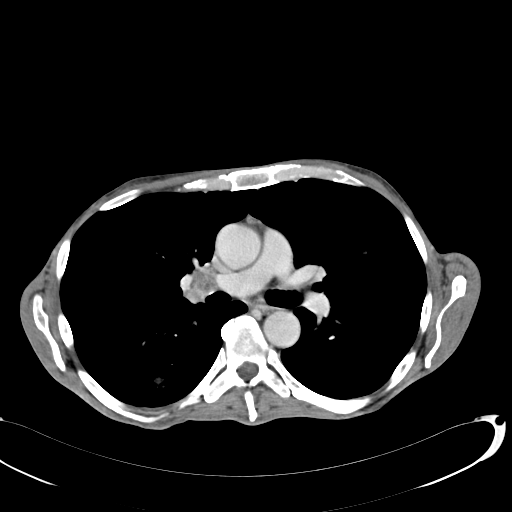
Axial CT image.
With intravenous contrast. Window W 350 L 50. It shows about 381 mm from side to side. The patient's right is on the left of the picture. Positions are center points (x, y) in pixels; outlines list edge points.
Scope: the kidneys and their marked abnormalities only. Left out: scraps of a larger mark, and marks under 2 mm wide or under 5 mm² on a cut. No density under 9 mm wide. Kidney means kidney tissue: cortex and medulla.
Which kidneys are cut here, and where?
This slice is about 21 cm above the level of the kidney and shows no kidney.
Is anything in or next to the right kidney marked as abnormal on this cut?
No.
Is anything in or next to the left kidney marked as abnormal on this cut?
No.